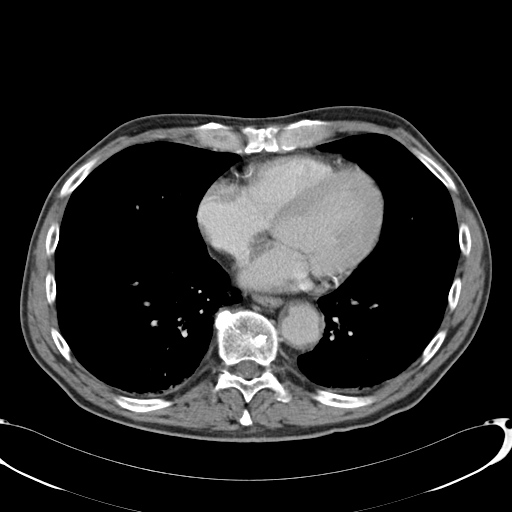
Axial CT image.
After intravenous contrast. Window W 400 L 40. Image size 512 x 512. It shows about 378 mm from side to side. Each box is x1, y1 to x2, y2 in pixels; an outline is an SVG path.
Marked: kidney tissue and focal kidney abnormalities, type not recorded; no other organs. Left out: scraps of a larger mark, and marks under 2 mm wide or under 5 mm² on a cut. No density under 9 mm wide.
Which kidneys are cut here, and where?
The slice lies above the level of the kidneys, by about 10 cm; no kidney tissue is cut.
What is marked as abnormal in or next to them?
None.